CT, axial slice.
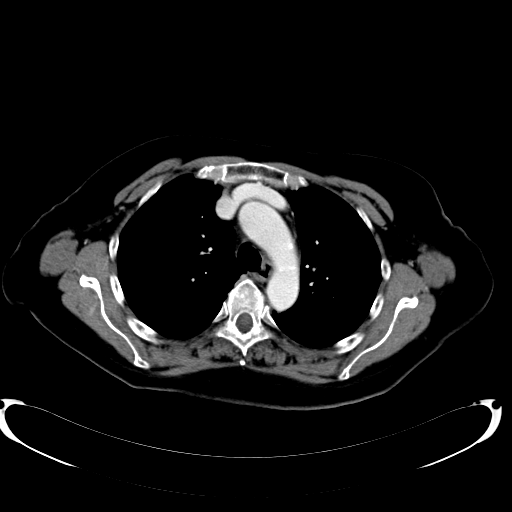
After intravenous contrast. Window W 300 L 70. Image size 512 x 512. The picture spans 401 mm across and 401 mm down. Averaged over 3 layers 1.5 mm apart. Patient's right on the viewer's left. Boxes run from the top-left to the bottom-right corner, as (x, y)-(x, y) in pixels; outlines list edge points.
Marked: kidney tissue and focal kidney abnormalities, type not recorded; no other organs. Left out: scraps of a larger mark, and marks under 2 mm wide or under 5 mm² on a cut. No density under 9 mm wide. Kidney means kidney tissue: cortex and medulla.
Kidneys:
This slice is roughly 17 cm above the level of the kidneys and shows no kidney.